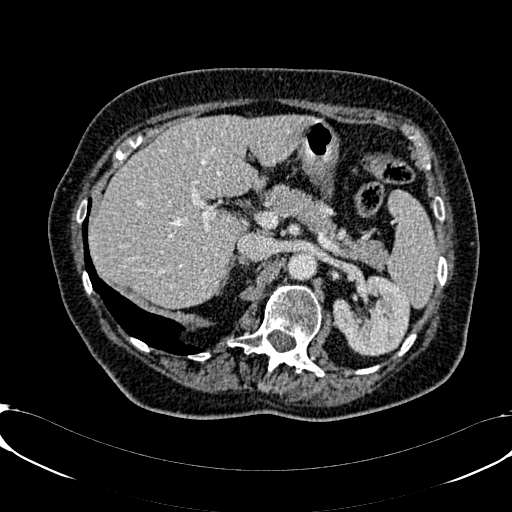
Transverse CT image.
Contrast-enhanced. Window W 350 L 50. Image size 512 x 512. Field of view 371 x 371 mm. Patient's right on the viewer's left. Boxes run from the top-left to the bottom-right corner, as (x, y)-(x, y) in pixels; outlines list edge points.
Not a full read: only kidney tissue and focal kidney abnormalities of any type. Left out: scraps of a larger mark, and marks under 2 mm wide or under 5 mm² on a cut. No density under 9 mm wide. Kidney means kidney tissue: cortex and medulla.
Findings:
The right kidney ends at about this level. Left kidney tissue: (331, 274)-(412, 358), cut through its middle third.
No focal abnormality is marked in the left kidney on this image.